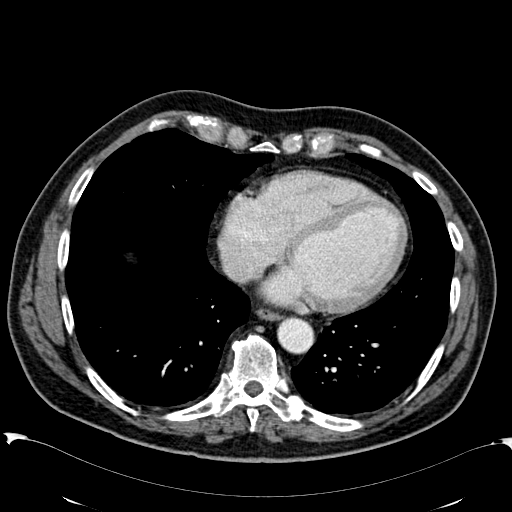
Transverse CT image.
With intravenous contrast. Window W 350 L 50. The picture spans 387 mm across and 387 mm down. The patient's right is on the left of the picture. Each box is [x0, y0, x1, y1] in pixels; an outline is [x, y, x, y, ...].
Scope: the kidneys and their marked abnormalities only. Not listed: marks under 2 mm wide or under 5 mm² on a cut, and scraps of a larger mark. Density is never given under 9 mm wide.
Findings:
The slice lies above the level of the kidneys, by roughly 7 cm; no kidney tissue is cut.